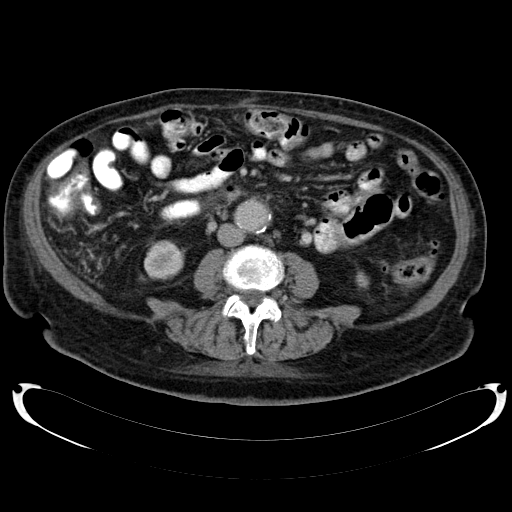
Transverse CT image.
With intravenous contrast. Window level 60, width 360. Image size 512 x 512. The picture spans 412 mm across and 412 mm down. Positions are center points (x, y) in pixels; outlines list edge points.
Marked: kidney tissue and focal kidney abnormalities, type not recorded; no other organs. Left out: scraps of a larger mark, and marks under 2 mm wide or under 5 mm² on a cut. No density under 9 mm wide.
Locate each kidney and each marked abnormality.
Right kidney tissue: outline (160, 241) (173, 242) (183, 254) (183, 267) (176, 275) (168, 278) (167, 280) (159, 280) (158, 278) (150, 277) (147, 271) (145, 270) (144, 266) (145, 258) (147, 257) (149, 250) (152, 248) (154, 244); the slice crosses its lower pole. Left kidney center (362, 280).
No focal abnormality is marked in the left kidney on this image.